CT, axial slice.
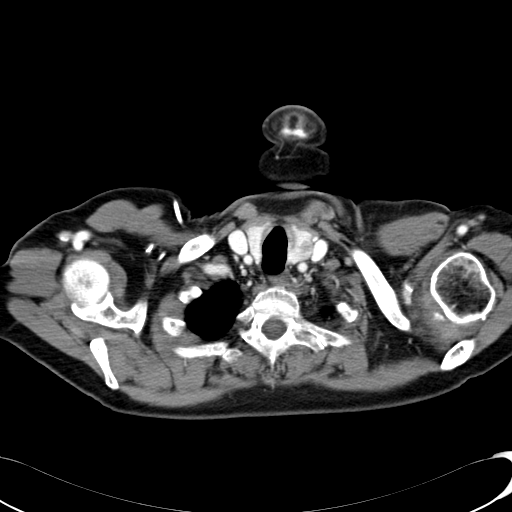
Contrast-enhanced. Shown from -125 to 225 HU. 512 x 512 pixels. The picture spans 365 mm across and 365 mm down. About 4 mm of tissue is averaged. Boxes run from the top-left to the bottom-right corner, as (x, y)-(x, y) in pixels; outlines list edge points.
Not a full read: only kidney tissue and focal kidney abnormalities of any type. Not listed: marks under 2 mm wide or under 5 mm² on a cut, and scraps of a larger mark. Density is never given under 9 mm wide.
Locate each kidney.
No kidney is on this slice, which lies about 23 cm above the level of the kidneys.
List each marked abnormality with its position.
None.